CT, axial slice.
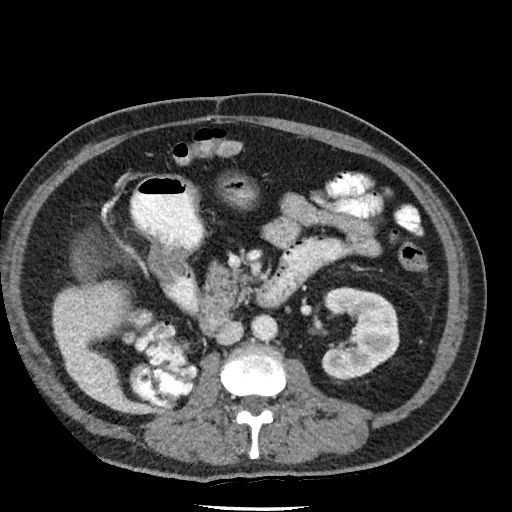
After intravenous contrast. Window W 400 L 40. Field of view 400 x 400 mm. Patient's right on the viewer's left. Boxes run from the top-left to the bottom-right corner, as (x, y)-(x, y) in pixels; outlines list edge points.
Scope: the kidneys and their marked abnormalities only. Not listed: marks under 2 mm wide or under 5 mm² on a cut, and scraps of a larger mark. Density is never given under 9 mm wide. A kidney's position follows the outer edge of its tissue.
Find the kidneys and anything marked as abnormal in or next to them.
There is no right kidney. Left kidney tissue: (321, 287)-(401, 380), cut through its middle third.
The left kidney shows no marked lesion here.